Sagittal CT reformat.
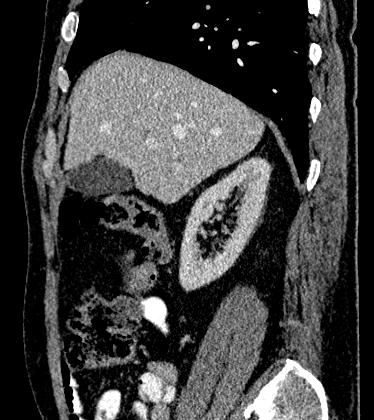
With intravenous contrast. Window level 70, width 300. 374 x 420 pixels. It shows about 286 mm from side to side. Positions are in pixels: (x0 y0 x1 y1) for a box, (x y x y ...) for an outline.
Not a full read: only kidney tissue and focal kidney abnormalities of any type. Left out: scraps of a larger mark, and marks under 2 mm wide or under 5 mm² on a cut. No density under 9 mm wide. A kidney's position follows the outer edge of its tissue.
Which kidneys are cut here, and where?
The right renal parenchyma is at (178 154 273 293).
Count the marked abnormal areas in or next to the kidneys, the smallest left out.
None.
No focal abnormality is marked in the right kidney on this image.